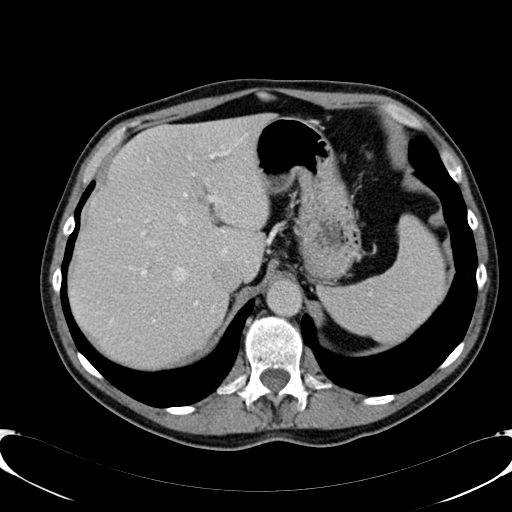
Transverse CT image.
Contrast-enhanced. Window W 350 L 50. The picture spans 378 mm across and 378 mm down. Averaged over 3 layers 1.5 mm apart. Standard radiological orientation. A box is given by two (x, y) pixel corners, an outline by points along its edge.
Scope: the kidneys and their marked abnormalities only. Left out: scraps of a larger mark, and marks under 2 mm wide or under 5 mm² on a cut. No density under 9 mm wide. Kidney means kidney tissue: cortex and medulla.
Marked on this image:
No kidney is on this slice, which lies less than 3 cm above the level of the kidney.